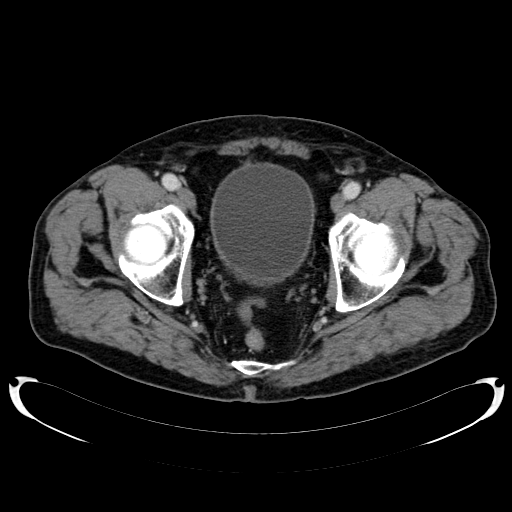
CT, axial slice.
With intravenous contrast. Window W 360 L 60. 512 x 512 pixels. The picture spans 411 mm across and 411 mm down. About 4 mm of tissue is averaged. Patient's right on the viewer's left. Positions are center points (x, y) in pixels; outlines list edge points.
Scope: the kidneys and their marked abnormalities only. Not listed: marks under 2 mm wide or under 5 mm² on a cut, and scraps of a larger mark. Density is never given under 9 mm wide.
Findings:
This slice is roughly 13 cm below the level of the kidneys and shows no kidney.